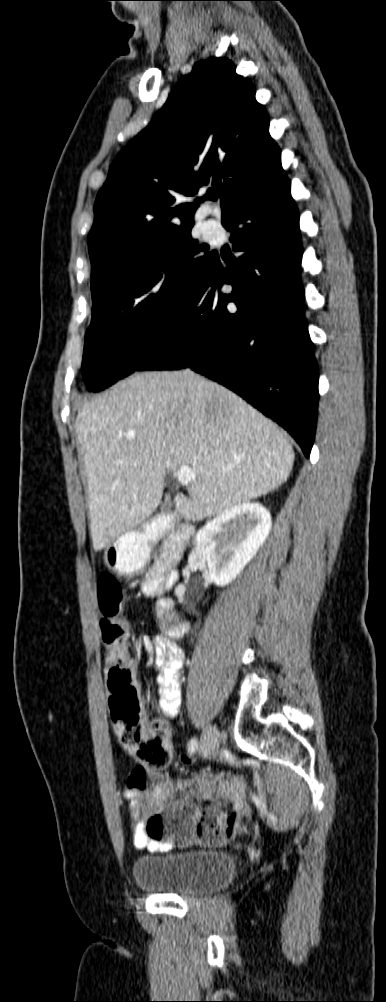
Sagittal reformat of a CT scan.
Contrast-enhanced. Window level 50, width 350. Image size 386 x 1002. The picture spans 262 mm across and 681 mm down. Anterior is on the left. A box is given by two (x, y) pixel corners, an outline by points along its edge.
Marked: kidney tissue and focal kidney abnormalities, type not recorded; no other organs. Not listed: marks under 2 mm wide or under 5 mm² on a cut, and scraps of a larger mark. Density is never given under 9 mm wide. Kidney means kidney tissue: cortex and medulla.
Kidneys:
The right renal parenchyma is at (191, 499)-(274, 589).
No focal abnormality is recorded in the right kidney on this cut.